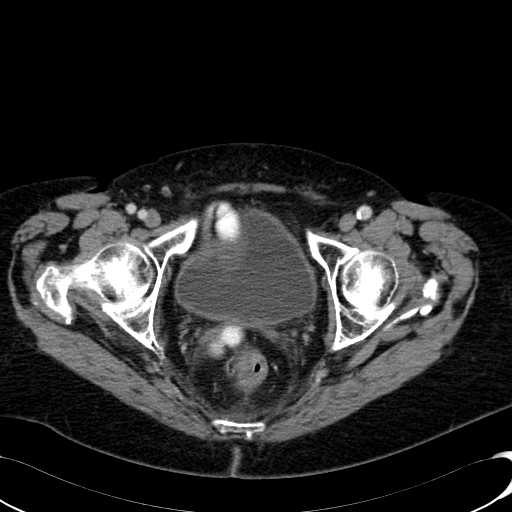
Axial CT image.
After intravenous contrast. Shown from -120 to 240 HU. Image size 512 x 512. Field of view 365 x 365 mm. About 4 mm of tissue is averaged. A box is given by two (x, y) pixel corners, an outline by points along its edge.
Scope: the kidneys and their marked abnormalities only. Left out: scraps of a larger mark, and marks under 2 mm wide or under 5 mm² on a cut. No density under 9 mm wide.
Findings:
The slice lies below the level of the kidneys, by roughly 14 cm; no kidney tissue is cut.